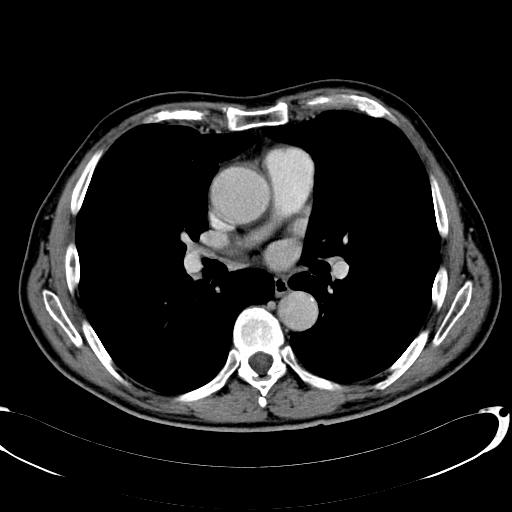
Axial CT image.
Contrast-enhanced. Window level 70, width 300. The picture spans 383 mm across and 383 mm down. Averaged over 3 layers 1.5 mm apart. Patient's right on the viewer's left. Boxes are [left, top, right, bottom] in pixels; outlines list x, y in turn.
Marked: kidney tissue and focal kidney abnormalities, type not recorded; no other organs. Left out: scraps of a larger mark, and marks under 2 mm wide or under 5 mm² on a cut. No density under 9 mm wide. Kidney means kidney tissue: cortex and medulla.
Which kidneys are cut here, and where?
This slice is roughly 15 cm above the level of the kidneys and shows no kidney.
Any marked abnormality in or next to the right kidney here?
No.
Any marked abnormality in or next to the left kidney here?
No.